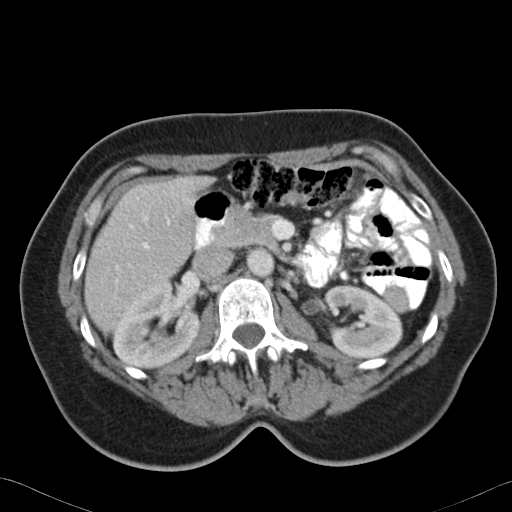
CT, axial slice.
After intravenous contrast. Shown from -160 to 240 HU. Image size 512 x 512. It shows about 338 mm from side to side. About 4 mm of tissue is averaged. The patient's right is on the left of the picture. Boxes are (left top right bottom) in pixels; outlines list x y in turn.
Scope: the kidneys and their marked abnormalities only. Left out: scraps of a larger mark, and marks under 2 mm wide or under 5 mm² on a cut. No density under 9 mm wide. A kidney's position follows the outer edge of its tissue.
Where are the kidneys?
Right kidney tissue: outline (165 284 171 287 171 301 168 306 168 321 166 309 155 314 149 321 149 328 145 340 150 343 152 339 158 336 172 336 175 333 180 318 183 315 189 313 197 315 200 331 191 347 185 353 172 361 152 369 144 369 132 364 128 364 120 359 114 348 113 337 116 328 119 325 123 315 139 296). Left kidney tissue: outline (343 285 360 287 361 289 366 290 374 295 377 295 388 302 396 312 403 328 402 339 394 348 386 354 369 359 352 357 340 351 334 343 331 336 332 328 357 331 366 328 369 325 365 320 362 319 365 314 365 312 363 310 355 312 349 305 340 305 331 307 327 303 326 295 329 290 333 287).
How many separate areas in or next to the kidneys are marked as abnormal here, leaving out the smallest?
None.
No focal abnormality is marked in either kidney on this image.